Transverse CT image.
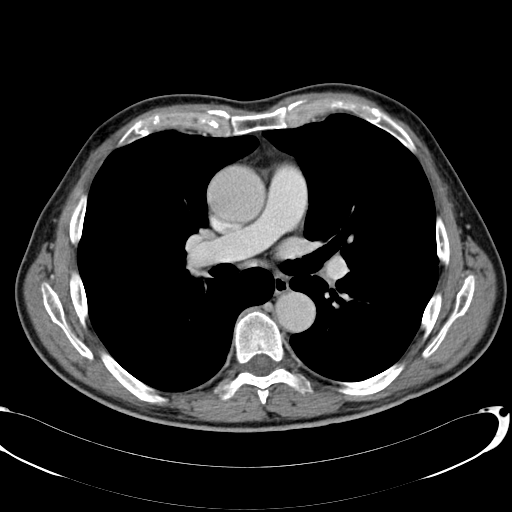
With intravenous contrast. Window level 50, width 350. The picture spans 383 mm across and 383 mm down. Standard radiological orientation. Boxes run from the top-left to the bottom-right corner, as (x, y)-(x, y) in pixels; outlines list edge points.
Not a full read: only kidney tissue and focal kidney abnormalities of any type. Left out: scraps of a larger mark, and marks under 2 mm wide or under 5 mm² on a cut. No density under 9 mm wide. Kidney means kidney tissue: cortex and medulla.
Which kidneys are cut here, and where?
The slice lies above the level of the kidneys, by about 16 cm; no kidney tissue is cut.
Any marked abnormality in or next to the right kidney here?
No.
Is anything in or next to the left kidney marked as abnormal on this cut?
No.